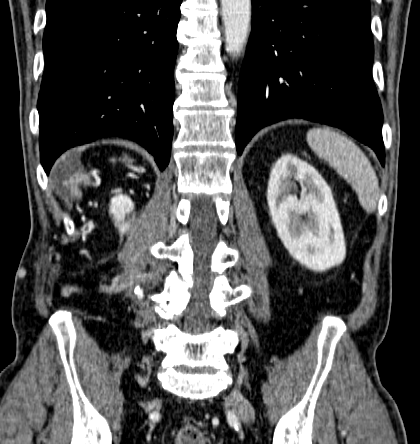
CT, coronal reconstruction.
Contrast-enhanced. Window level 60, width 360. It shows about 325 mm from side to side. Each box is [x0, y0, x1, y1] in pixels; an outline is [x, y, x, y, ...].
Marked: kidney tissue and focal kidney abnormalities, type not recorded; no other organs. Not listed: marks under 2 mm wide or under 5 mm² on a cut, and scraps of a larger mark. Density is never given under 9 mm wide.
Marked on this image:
There is no right kidney. Left kidney tissue: outline [283, 153, 292, 153, 300, 159, 303, 159, 307, 163, 312, 165, 320, 173, 333, 193, 335, 205, 338, 210, 340, 220, 342, 222, 347, 252, 342, 264, 330, 268, 324, 272, 314, 272, 308, 268, 305, 268, 297, 260, 295, 260, 283, 246, 278, 236, 277, 230, 273, 225, 272, 218, 269, 213, 267, 198, 268, 182, 269, 175, 271, 173, 274, 163, 278, 157].
The left kidney shows no marked focal lesion here.